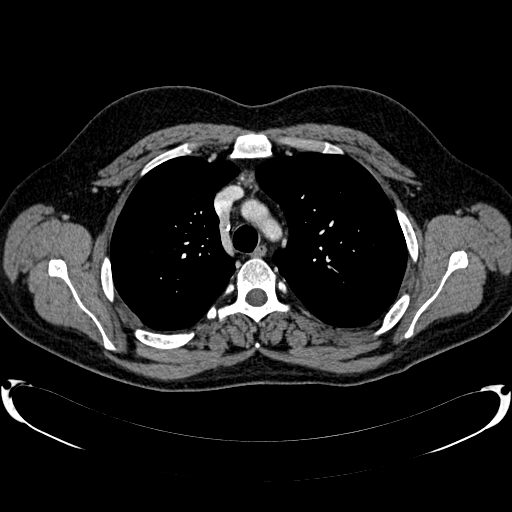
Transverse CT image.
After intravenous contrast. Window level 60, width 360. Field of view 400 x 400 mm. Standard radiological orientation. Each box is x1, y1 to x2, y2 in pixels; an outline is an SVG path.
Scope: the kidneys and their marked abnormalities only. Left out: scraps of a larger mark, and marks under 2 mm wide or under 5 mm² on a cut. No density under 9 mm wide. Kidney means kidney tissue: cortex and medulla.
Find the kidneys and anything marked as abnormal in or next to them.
This slice is about 21 cm above the level of the kidneys and shows no kidney.